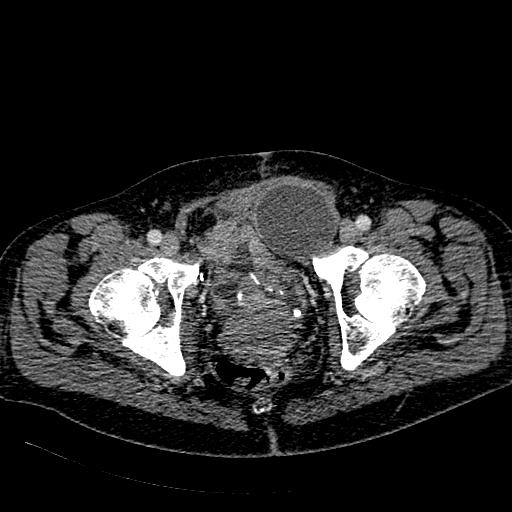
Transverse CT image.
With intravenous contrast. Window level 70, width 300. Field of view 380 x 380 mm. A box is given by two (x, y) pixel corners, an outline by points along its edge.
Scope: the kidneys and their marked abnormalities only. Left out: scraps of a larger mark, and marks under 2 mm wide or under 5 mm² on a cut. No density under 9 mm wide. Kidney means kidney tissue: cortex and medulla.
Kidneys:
This slice is about 16 cm below the level of the kidneys and shows no kidney.